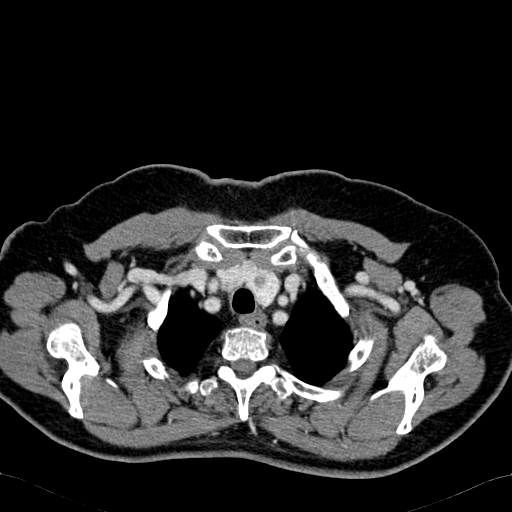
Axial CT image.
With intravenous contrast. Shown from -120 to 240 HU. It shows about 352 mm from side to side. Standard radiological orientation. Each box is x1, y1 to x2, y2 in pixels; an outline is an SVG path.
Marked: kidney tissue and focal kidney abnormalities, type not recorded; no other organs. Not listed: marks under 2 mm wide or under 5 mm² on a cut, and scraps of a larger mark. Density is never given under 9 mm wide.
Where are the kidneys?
The slice lies above the level of the kidney, by roughly 24 cm; no kidney tissue is cut.
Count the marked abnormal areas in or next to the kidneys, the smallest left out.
None.